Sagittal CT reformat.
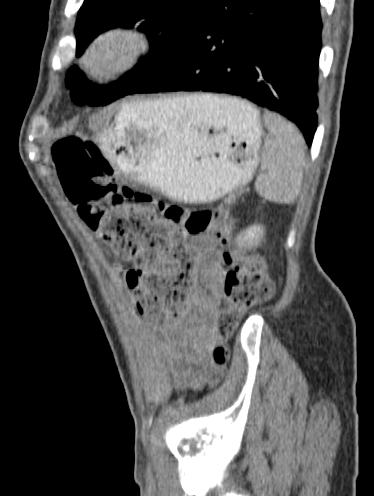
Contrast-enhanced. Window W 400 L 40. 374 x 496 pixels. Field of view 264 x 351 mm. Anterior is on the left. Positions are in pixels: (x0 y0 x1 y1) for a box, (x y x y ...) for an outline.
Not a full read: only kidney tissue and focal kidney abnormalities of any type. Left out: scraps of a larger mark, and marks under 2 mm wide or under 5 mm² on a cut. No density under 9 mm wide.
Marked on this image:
Left kidney tissue: (233 223 267 248).
No focal lesion is recorded in the left kidney on this cut.